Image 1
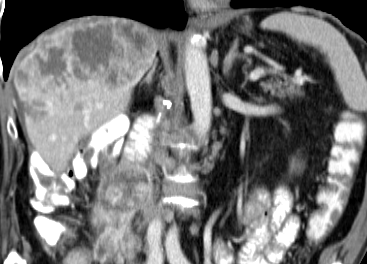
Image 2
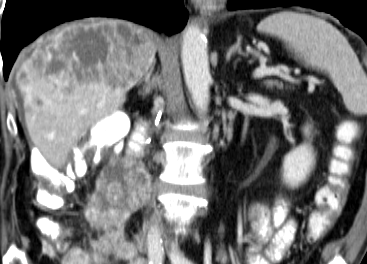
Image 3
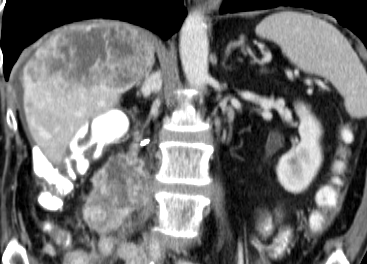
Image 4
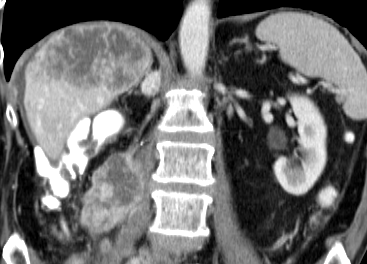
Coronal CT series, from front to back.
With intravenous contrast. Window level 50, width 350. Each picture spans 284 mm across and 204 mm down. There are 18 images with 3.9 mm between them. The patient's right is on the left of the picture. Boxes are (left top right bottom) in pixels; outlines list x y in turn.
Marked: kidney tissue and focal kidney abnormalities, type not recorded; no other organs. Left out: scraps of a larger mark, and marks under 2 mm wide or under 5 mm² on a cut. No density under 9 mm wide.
Left kidney: first seen on image 2. Image 3: left kidney (274 103 323 196). Images 1 to 4: no lesion recorded.
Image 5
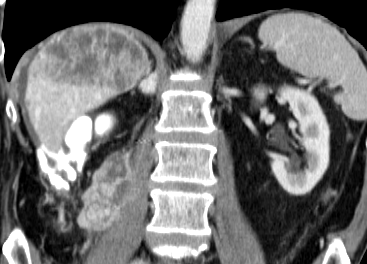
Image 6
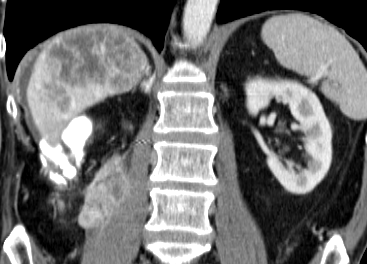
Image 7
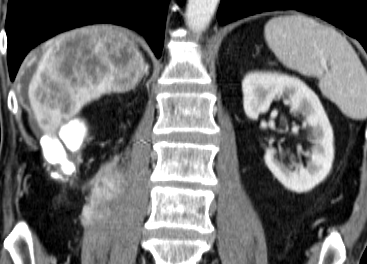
Image 7: left kidney (240 69 336 196). No lesion is marked on images 5 to 7.
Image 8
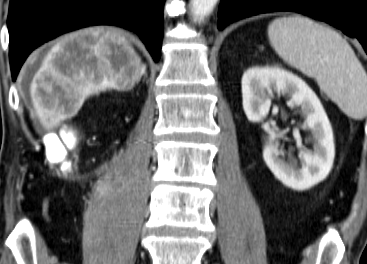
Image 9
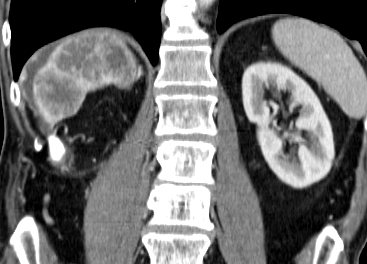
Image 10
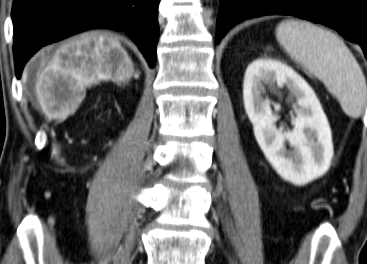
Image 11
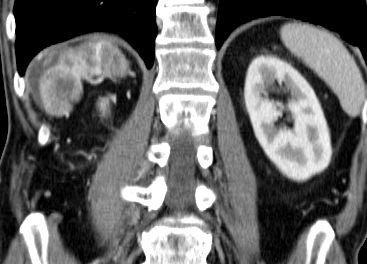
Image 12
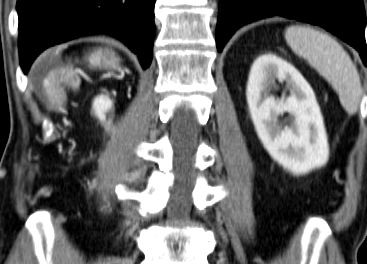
On image 10, left kidney (242 55 335 187). Images 8 to 12: no lesion recorded.
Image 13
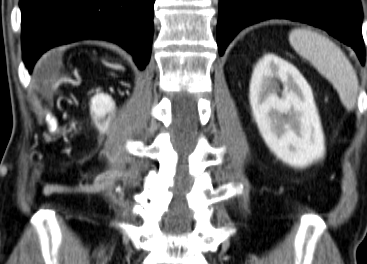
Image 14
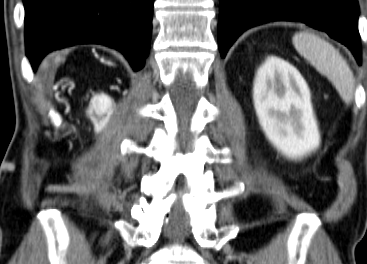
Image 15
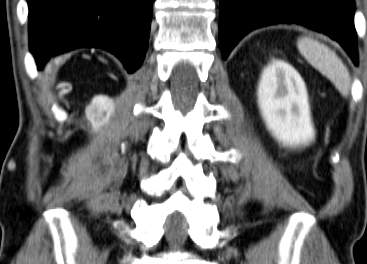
Image 14: left kidney (251 53 322 161). No lesion is marked on images 13 to 15.
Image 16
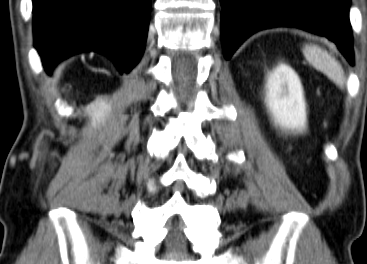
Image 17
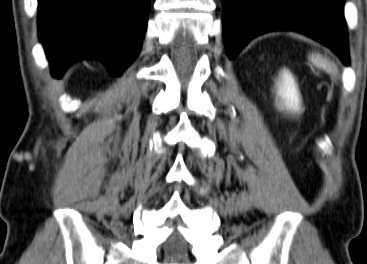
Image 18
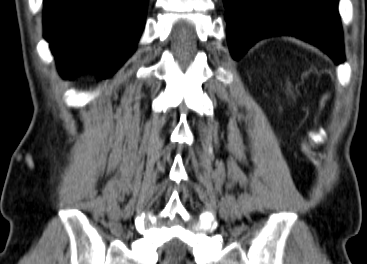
No lesion is marked on images 16 to 18. Left kidney: last seen on image 17.
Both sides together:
There is no right kidney.
The left kidney measures about 12 cm from pole to pole (tissue volume about 160 mL), with no marked lesions.